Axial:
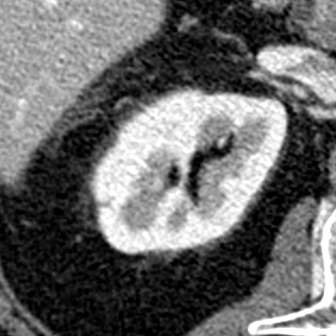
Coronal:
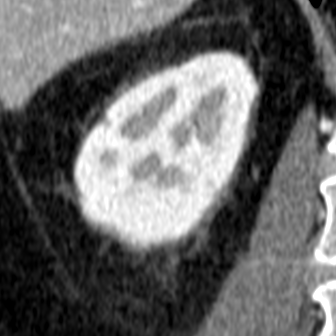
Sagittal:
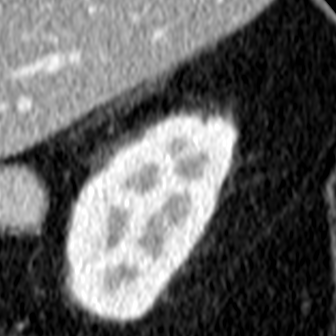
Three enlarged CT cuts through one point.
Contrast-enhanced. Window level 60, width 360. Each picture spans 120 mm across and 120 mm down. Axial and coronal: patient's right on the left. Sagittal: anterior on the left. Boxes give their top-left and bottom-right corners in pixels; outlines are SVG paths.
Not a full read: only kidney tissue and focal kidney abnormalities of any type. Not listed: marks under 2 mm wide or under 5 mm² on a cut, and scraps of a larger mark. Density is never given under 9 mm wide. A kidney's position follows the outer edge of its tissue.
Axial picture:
Right kidney tissue: x1=92 y1=90 x2=291 y2=256.
The right kidney has an abnormality of 6 by 3 mm, lateral part, at x1=92 y1=200 x2=112 y2=210.
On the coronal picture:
Right kidney x1=73 y1=47 x2=258 y2=255.
Right renal abnormality, at x1=94 y1=115 x2=111 y2=127; smaller than 5 mm in this plane.
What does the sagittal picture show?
Right kidney x1=64 y1=113 x2=240 y2=322.
Right renal abnormality, at x1=200 y1=115 x2=211 y2=127; under 5 mm on this cut.
Axial x1=92 y1=200 x2=112 y2=210, coronal x1=94 y1=115 x2=111 y2=127 and sagittal x1=200 y1=115 x2=211 y2=127 show the same abnormality: right kidney, lateral upper pole, transverse 6 mm, AP 2 mm, craniocaudal 3 mm.